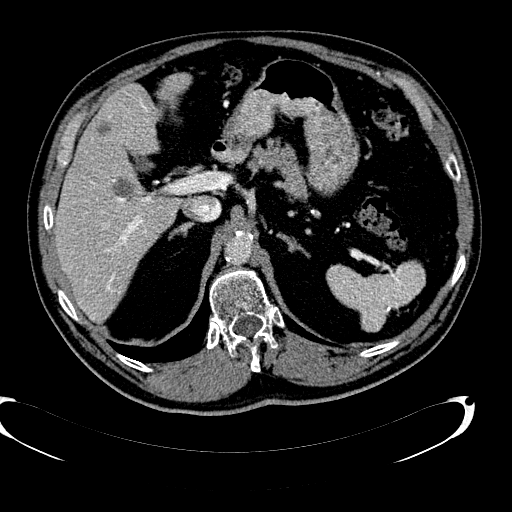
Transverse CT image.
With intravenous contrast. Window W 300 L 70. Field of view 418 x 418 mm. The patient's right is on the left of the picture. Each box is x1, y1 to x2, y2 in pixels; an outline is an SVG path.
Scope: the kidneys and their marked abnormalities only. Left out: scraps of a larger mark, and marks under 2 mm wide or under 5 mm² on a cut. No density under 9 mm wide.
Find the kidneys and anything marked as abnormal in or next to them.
This slice is less than 3 cm above the level of the kidneys and shows no kidney.